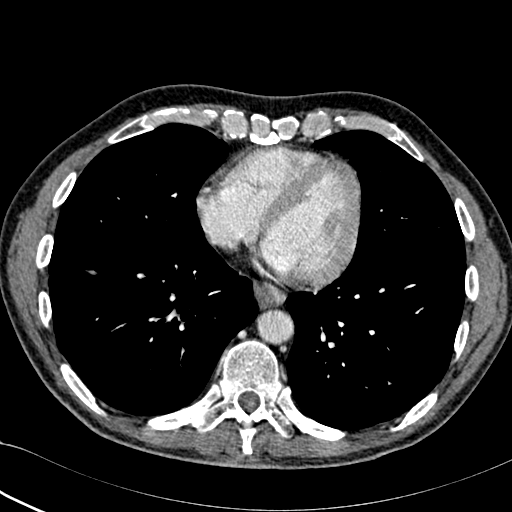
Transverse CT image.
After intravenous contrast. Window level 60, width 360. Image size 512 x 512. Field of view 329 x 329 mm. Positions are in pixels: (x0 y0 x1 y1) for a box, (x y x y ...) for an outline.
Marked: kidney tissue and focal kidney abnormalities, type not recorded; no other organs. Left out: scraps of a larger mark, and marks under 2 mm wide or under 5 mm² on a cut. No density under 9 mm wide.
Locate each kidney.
This slice is about 8 cm above the level of the kidney and shows no kidney.
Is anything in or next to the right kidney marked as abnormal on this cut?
No.
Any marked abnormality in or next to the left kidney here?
No.